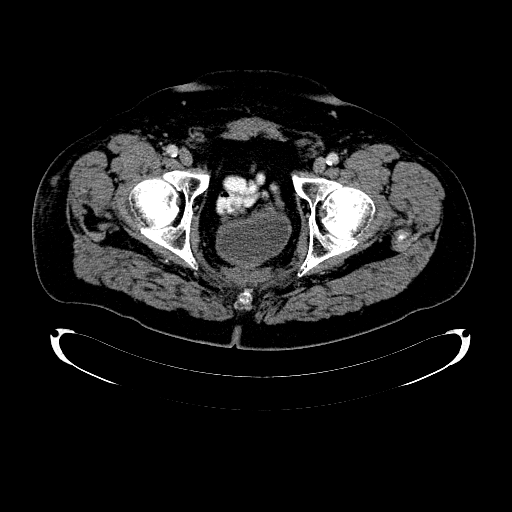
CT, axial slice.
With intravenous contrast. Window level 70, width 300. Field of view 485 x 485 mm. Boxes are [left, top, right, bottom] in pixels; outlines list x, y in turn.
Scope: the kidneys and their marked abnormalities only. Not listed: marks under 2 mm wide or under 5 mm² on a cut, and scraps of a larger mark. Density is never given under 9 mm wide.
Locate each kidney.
No kidney is on this slice, which lies roughly 15 cm below the level of the kidneys.
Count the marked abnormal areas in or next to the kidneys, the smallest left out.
None.